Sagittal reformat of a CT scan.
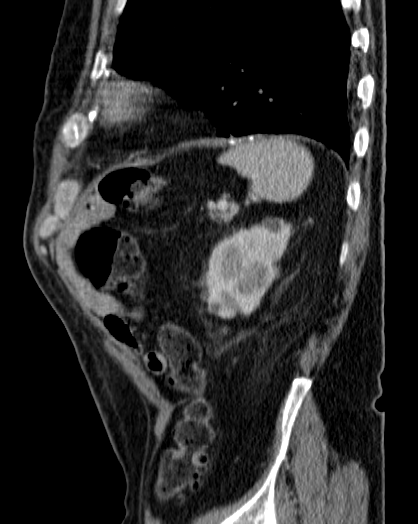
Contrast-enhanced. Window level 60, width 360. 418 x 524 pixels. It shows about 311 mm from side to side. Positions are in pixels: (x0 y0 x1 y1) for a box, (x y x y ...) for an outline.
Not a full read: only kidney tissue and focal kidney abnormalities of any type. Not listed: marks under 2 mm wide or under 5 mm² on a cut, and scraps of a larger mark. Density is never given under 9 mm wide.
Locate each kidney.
Left kidney tissue: outline (276 218 283 218 284 221 291 228 291 237 288 242 286 250 279 261 278 277 273 281 270 288 263 297 260 306 249 316 244 316 239 312 232 318 221 318 218 314 219 306 216 303 213 302 208 304 208 270 209 260 213 248 217 244 237 233 243 228 255 227 263 223 269 231 272 233 277 233 280 229 280 226).
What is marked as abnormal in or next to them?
10 x 7 mm abnormality of the left kidney, anterior lower pole, at (209 301 221 315).
14 x 10 mm abnormality of the left kidney, upper pole, at (263 215 282 234); average density 20 HU, close to water in density, lower than the kidney tissue beside it (about 110 HU).